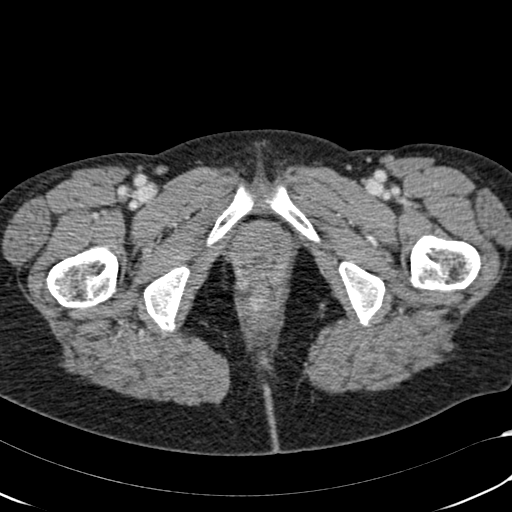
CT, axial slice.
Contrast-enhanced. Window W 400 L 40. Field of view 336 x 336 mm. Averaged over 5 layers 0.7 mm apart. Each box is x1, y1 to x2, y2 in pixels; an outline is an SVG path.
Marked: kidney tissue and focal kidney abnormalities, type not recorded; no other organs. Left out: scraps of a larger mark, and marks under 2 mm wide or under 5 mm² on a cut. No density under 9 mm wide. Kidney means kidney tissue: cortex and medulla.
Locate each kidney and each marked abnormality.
No kidney is on this slice, which lies roughly 20 cm below the level of the kidneys.